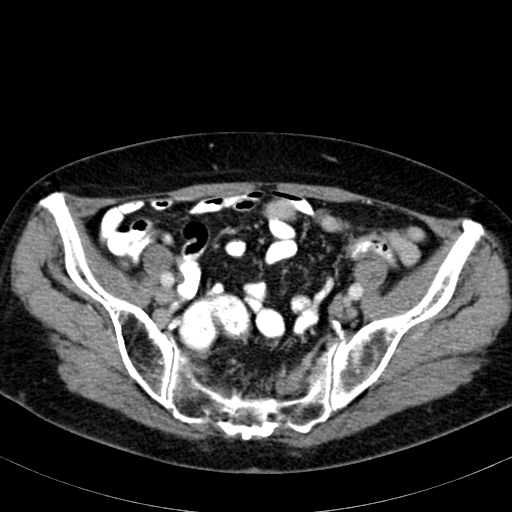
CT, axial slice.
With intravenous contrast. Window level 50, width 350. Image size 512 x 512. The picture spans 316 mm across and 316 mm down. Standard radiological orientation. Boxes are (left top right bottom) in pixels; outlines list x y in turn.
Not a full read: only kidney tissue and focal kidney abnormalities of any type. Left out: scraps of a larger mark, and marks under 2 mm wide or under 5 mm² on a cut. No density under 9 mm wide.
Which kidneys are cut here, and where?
The slice lies below the level of the kidneys, by roughly 11 cm; no kidney tissue is cut.
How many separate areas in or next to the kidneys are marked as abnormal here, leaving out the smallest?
None.